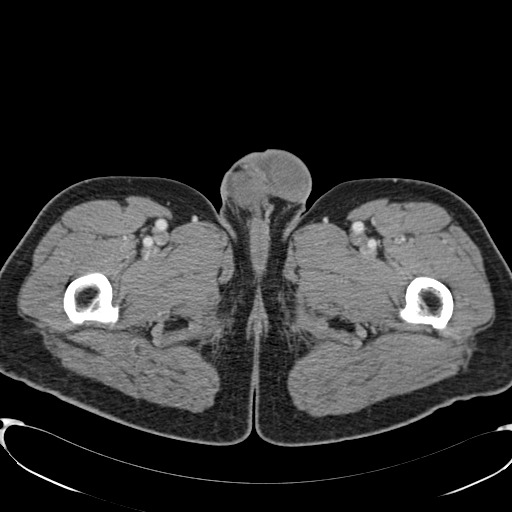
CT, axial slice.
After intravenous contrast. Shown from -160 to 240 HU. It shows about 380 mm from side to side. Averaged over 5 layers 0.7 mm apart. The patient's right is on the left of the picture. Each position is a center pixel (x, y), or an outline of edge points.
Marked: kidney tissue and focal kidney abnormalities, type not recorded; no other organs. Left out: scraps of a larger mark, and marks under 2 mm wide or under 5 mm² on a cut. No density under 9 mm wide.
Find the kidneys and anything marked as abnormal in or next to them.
The slice lies below the level of the kidney, by roughly 26 cm; no kidney tissue is cut.